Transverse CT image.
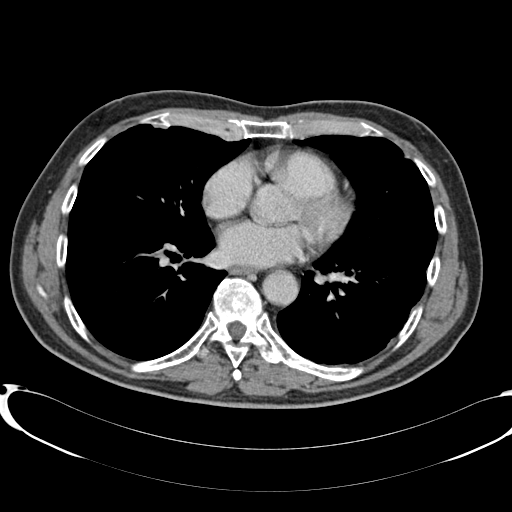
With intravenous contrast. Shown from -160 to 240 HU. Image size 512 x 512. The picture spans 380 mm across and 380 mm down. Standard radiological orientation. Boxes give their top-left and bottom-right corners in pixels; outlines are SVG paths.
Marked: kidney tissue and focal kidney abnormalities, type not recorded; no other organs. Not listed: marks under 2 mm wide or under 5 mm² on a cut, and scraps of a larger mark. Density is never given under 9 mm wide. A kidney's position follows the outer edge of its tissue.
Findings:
This slice is about 15 cm above the level of the kidney and shows no kidney.